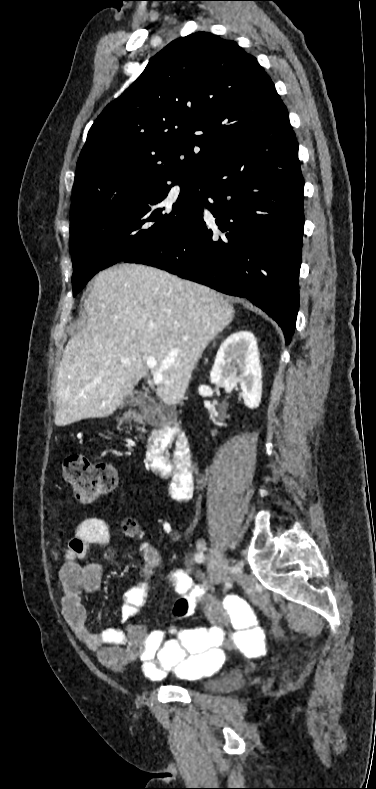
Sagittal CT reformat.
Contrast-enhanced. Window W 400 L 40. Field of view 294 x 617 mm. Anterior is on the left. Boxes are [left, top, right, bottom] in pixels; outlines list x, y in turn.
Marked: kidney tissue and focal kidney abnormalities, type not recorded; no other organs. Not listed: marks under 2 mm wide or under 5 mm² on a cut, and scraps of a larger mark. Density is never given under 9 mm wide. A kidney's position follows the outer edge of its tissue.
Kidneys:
Right kidney tissue: outline [241, 330, 251, 332, 258, 339, 256, 348, 258, 351, 258, 356, 262, 361, 260, 379, 262, 393, 260, 404, 254, 408, 248, 407, 245, 404, 242, 398, 243, 390, 240, 385, 230, 385, 227, 387, 219, 387, 216, 386, 210, 378, 210, 374, 213, 371, 214, 361, 218, 355, 219, 347, 227, 338].
No abnormality is recorded in the right kidney on this cut.